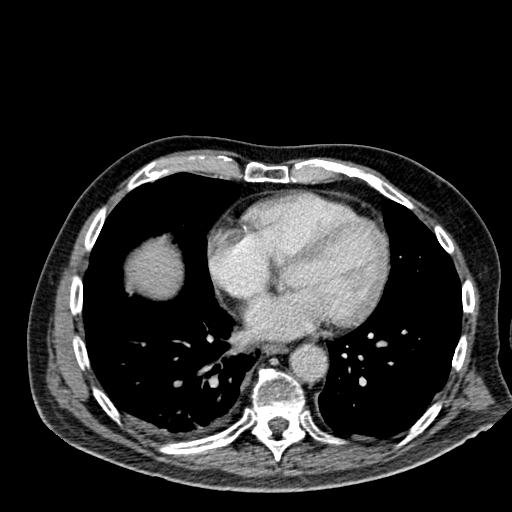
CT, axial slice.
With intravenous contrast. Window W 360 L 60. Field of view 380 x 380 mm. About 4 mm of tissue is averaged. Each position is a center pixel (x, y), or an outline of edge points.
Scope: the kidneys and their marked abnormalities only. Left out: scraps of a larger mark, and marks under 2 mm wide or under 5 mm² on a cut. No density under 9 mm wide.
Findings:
This slice is about 10 cm above the level of the kidney and shows no kidney.